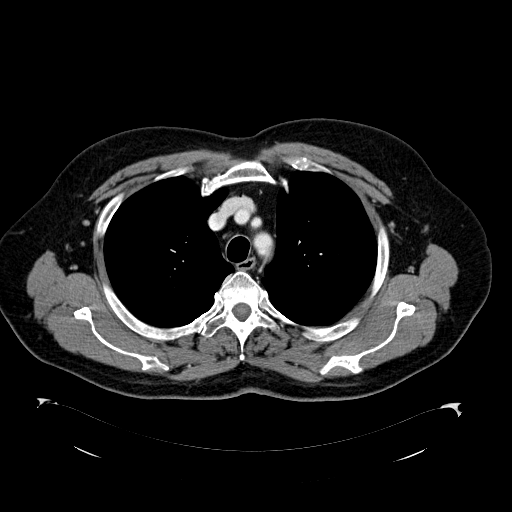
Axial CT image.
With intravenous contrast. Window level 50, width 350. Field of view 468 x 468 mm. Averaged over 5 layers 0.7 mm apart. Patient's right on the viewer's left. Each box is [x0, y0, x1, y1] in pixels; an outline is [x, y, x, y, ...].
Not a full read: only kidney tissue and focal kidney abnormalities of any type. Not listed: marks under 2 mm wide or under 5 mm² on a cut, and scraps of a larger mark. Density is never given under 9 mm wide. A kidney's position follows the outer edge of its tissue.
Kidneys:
This slice is about 21 cm above the level of the kidneys and shows no kidney.